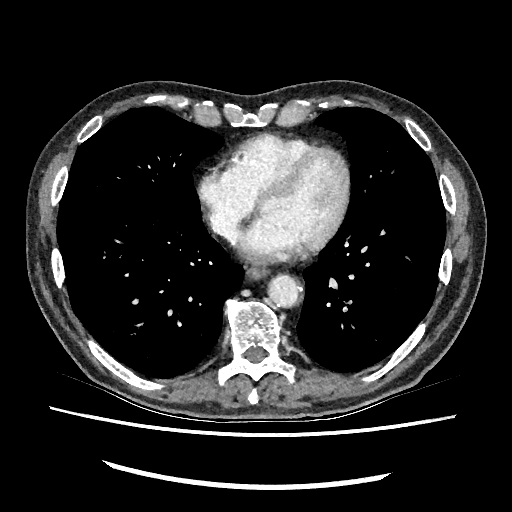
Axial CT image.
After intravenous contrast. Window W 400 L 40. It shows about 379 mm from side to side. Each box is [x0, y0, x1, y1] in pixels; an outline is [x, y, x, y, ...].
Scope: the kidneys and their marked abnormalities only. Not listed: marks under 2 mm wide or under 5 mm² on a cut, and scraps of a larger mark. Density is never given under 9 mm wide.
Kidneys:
The slice lies above the level of the kidneys, by about 10 cm; no kidney tissue is cut.